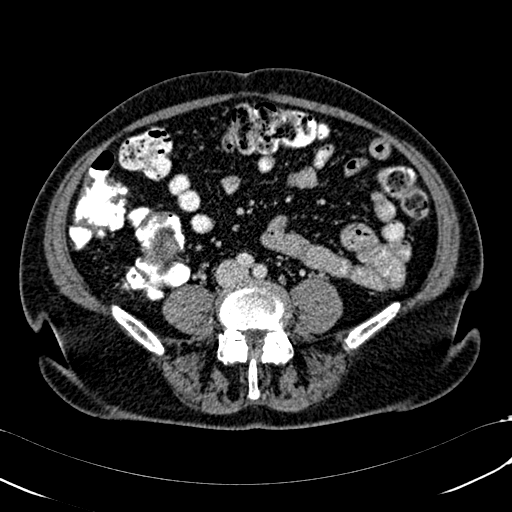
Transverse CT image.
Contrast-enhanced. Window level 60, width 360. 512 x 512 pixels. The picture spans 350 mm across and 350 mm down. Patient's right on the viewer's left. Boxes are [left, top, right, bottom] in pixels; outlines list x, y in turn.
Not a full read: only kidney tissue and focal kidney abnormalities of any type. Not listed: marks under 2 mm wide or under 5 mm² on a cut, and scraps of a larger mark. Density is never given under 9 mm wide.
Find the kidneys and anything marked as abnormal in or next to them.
This slice is less than 3 cm below the level of the kidneys and shows no kidney.